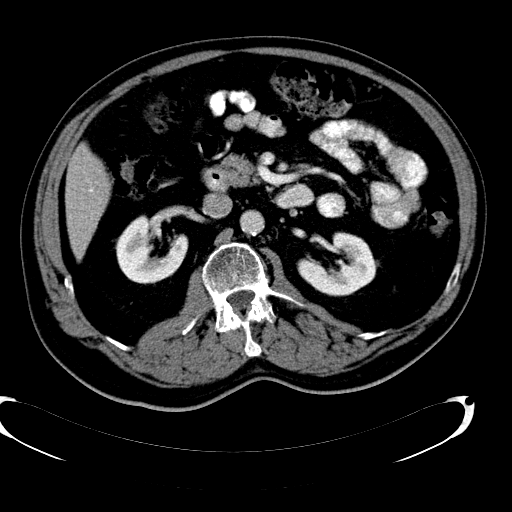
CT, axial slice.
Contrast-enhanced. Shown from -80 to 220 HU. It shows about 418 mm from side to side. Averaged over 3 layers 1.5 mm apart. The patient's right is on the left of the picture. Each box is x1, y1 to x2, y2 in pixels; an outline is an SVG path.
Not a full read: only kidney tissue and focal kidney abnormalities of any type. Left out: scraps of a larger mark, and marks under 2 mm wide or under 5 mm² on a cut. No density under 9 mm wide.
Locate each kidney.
Right kidney tissue: x1=115 y1=215 x2=189 y2=285, at the level of its interpolar region. Left kidney x1=297 y1=231 x2=378 y2=297, at the level of its interpolar region.
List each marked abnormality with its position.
No abnormality is recorded in either kidney on this cut.